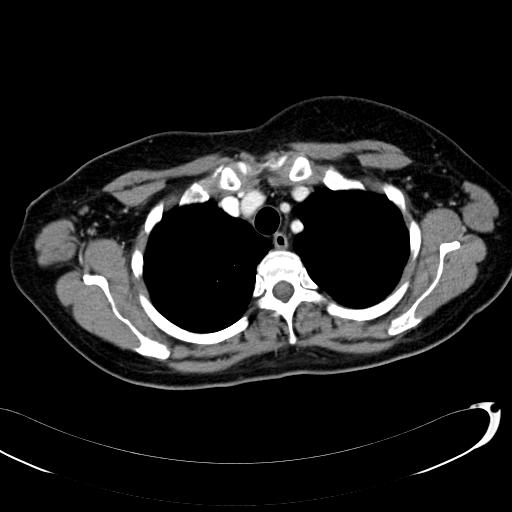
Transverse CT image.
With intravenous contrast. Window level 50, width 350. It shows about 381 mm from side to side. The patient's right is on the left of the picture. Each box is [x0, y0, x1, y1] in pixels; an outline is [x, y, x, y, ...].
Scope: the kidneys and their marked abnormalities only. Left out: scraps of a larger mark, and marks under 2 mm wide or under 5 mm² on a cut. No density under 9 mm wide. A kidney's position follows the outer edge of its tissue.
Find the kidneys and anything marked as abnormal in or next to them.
No kidney is on this slice, which lies roughly 23 cm above the level of the kidneys.